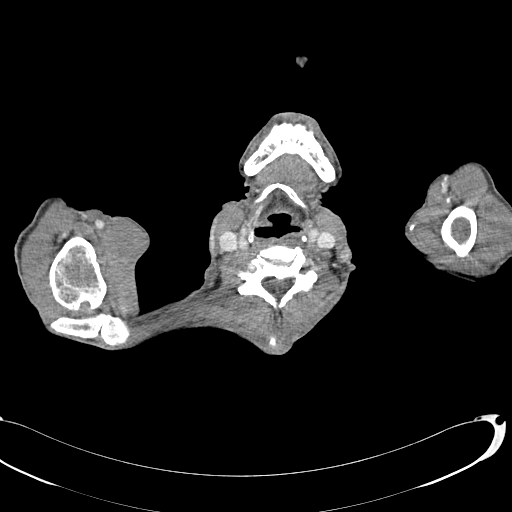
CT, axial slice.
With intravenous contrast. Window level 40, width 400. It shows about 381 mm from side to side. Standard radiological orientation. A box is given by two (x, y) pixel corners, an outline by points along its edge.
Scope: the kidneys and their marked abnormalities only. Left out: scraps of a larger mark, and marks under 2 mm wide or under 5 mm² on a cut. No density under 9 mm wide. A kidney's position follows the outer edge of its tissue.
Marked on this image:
This slice is roughly 36 cm above the level of the kidney and shows no kidney.